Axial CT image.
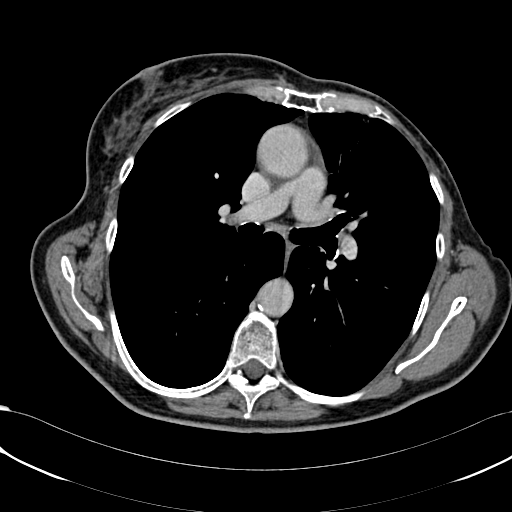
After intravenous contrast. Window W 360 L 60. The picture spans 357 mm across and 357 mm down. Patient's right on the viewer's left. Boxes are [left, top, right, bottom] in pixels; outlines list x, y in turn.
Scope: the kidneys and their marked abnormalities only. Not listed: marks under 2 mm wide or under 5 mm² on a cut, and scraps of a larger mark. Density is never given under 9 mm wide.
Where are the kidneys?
The slice lies above the level of the kidneys, by roughly 18 cm; no kidney tissue is cut.
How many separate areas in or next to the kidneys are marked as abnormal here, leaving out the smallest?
None.